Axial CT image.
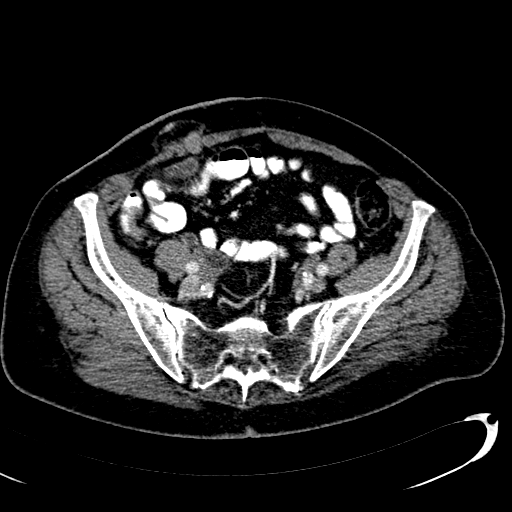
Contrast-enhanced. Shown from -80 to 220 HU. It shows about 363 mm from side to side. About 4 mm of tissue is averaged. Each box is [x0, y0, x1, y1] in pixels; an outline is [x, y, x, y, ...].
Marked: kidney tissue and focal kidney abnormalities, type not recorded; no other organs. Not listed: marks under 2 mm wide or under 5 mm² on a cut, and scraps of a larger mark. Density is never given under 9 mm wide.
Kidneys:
This slice is about 6 cm below the level of the kidneys and shows no kidney.